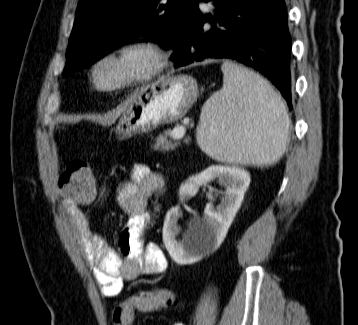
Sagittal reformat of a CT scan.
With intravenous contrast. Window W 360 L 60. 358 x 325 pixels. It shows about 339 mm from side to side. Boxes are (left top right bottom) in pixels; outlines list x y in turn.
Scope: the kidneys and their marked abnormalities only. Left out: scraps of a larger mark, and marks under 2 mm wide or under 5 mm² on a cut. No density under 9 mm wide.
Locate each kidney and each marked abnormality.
Left kidney tissue: in two parts, outline (175 207 178 207 177 216 178 217 177 219 178 235 177 236 182 240 182 245 191 255 200 258 200 261 187 266 179 266 173 261 167 251 163 239 163 225 165 218 169 211) and outline (210 165 223 165 235 168 244 168 248 172 250 177 250 184 245 193 240 209 234 217 222 244 217 248 216 235 202 216 210 203 215 207 222 201 225 193 225 188 220 184 216 178 215 178 207 184 203 184 199 187 193 196 185 198 181 198 179 196 179 190 182 184 186 182 189 178 200 173).
- 40 x 33 mm focal abnormality of the left kidney, lower third, outline (195 216 204 218 209 223 216 234 216 247 214 252 211 255 203 258 197 258 190 255 182 246 182 235 189 225 190 221 189 218); attenuation near 10 HU, close to water in density.